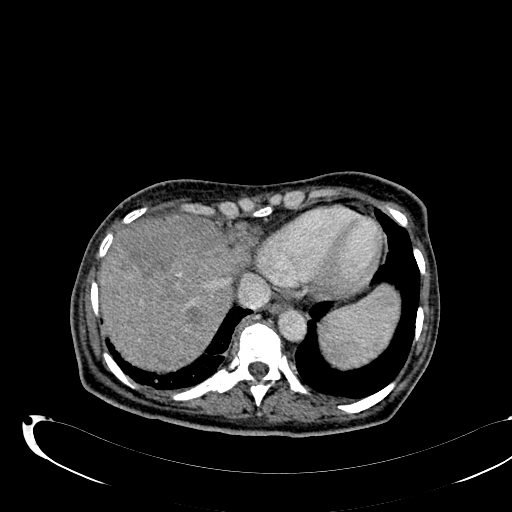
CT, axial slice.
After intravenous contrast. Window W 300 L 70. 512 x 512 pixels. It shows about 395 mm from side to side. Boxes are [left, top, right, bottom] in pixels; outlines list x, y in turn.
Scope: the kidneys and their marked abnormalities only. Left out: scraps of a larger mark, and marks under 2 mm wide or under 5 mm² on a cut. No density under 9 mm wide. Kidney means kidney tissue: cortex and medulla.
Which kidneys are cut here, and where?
The slice lies above the level of the kidneys, by about 3 cm; no kidney tissue is cut.
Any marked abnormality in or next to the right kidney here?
No.
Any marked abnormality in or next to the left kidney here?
No.